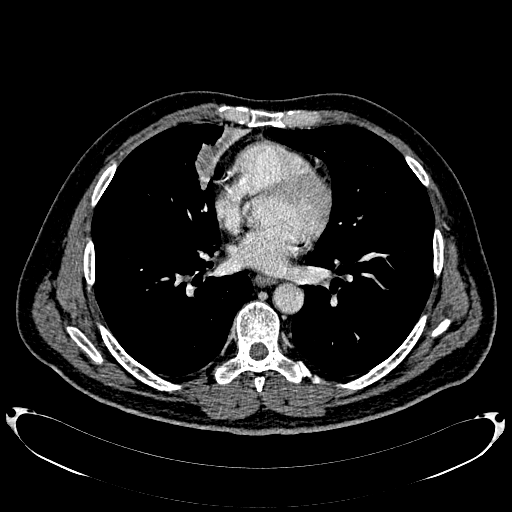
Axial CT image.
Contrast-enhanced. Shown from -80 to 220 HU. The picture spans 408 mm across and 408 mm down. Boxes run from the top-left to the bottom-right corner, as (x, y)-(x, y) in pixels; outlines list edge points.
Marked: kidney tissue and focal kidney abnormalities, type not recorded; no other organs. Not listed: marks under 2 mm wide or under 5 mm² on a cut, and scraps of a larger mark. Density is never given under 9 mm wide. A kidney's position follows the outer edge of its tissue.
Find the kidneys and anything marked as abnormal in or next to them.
The slice lies above the level of the kidneys, by about 15 cm; no kidney tissue is cut.